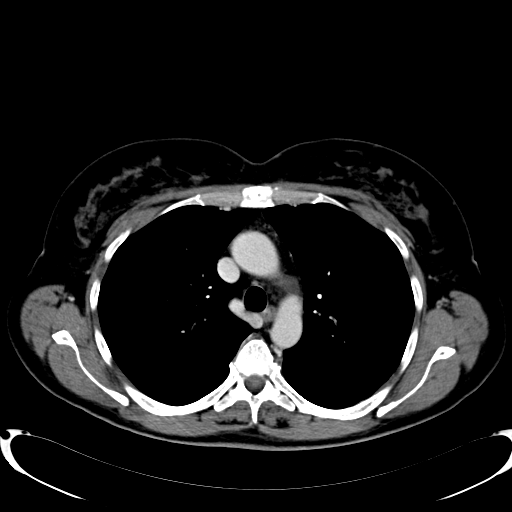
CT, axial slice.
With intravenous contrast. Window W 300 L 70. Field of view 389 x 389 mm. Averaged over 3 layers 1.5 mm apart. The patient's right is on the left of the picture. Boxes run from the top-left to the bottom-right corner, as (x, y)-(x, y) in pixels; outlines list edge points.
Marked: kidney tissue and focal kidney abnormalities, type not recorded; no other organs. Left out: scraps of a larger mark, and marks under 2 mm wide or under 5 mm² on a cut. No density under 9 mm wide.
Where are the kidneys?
The slice lies above the level of the kidneys, by roughly 17 cm; no kidney tissue is cut.
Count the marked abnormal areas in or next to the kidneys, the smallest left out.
None.